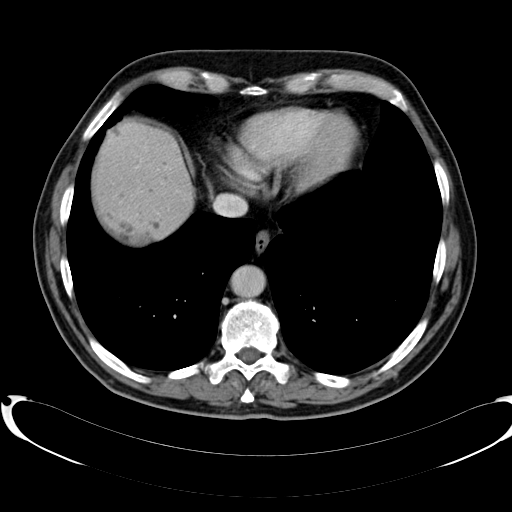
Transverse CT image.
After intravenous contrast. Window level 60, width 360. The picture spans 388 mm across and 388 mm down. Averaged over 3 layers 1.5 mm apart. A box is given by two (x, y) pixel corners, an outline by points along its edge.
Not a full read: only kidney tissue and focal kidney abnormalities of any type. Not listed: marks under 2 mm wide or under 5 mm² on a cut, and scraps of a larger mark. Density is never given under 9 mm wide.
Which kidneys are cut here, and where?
No kidney is on this slice, which lies roughly 8 cm above the level of the kidneys.
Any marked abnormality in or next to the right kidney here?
No.
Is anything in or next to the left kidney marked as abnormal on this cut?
No.